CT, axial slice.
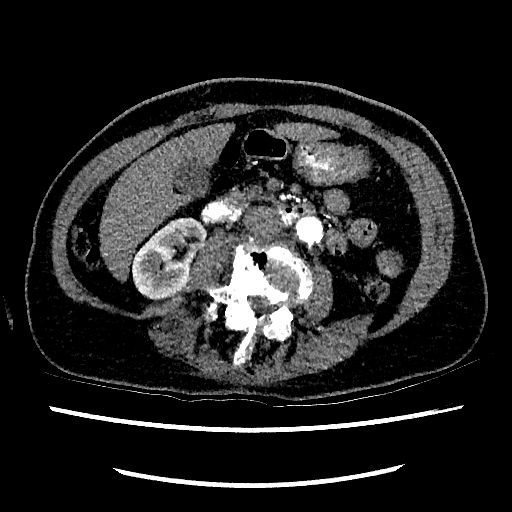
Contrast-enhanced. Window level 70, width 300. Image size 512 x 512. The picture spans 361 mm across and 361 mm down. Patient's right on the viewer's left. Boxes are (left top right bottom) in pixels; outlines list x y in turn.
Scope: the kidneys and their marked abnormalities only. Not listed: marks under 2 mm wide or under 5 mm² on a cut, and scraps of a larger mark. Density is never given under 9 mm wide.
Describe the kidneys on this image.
The right renal parenchyma is at (131 216 208 300). This cut lies at the very end of the left kidney.
No focal abnormality is recorded in the right kidney on this cut.